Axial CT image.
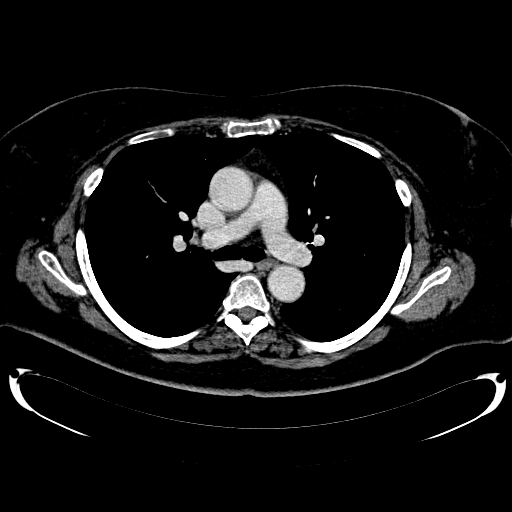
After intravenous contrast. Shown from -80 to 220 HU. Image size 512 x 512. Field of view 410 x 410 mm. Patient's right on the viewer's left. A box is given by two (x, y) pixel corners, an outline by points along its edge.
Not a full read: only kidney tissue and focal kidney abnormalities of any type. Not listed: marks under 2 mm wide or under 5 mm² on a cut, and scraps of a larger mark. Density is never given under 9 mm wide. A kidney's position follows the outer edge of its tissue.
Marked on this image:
The slice lies above the level of the kidney, by about 21 cm; no kidney tissue is cut.